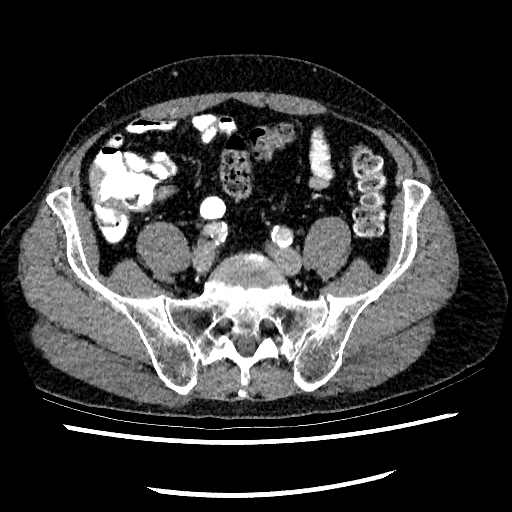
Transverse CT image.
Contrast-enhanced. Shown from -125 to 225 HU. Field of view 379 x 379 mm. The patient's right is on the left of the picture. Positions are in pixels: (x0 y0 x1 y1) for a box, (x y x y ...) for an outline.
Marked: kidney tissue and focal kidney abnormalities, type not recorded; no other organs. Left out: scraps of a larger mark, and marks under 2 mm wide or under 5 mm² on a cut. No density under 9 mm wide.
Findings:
No kidney is on this slice, which lies about 9 cm below the level of the kidneys.